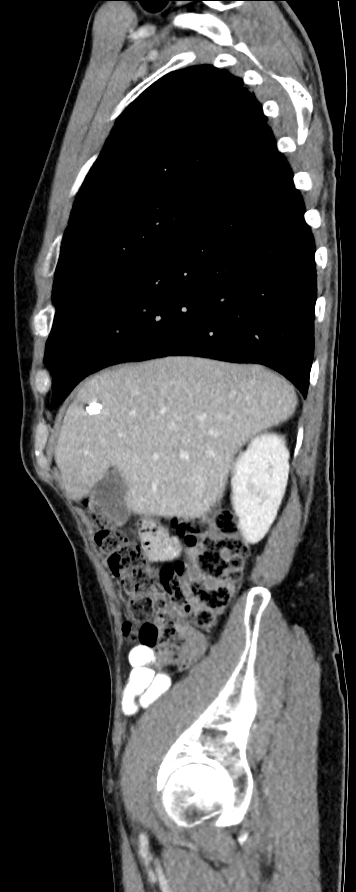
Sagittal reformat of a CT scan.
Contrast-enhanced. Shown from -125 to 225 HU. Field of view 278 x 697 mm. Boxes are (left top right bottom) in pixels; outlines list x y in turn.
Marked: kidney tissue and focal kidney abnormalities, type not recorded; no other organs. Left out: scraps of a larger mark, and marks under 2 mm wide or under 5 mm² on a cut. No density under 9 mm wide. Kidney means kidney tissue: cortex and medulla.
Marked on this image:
Right kidney (230 431 291 545).
No focal abnormality is marked in the right kidney on this image.